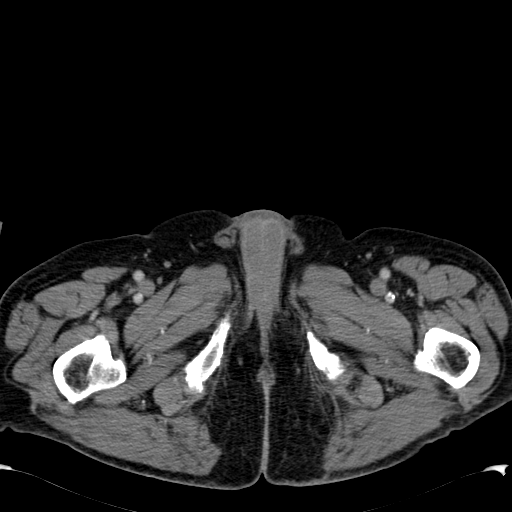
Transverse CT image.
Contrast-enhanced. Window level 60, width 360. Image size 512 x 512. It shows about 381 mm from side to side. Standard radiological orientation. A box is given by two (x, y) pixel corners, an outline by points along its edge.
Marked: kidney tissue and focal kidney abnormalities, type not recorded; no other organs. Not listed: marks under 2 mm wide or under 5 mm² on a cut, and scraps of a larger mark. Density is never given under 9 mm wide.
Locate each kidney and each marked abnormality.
The slice lies below the level of the kidneys, by about 26 cm; no kidney tissue is cut.